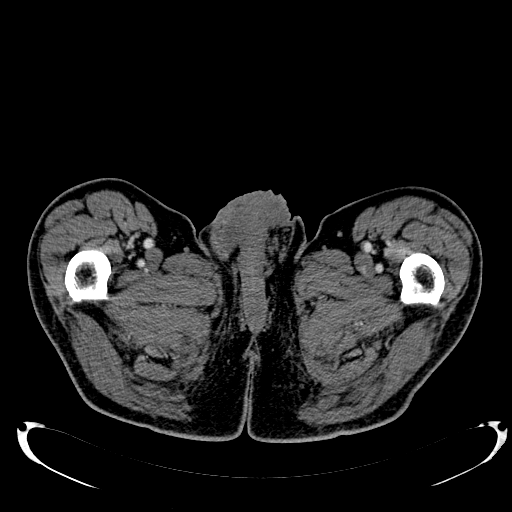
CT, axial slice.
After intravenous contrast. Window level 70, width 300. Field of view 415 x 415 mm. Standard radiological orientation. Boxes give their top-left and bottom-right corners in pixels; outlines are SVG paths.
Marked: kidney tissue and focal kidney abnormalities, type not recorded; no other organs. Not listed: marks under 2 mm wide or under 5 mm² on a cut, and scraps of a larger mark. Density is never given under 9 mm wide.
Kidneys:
No kidney is on this slice, which lies roughly 24 cm below the level of the kidneys.